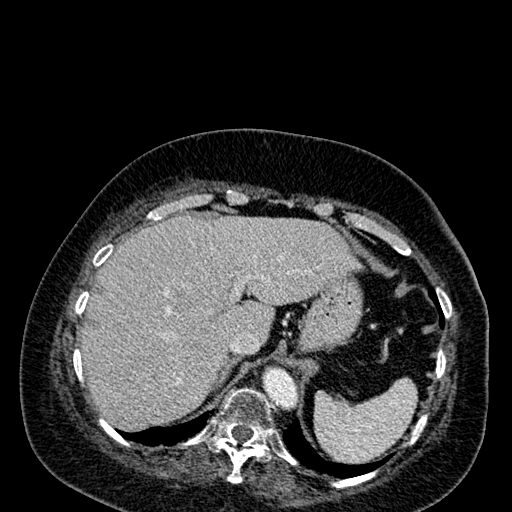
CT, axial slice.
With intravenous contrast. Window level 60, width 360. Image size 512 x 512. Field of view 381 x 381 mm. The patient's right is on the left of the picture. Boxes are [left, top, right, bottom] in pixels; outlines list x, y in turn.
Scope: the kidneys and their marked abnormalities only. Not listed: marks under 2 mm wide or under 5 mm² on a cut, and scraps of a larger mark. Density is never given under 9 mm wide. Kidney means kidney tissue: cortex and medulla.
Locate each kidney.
The slice lies above the level of the kidneys, by less than 3 cm; no kidney tissue is cut.
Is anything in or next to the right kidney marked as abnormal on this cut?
No.
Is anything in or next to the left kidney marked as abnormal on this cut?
No.